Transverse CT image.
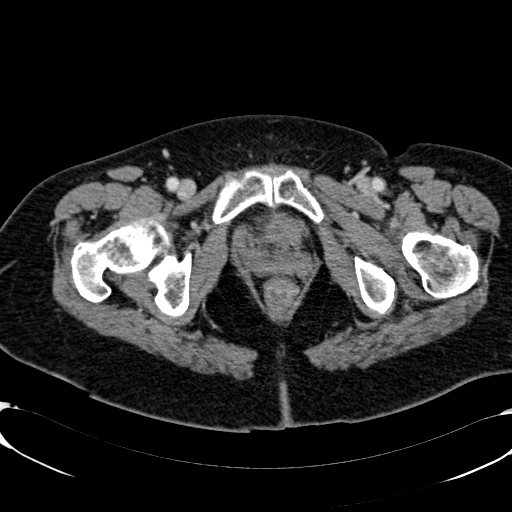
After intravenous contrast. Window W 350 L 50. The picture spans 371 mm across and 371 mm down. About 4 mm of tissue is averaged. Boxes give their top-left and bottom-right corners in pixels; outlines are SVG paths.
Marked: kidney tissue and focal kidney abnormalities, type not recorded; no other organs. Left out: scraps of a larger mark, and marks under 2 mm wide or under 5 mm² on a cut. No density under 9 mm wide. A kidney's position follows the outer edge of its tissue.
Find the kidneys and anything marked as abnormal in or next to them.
This slice is about 19 cm below the level of the kidneys and shows no kidney.